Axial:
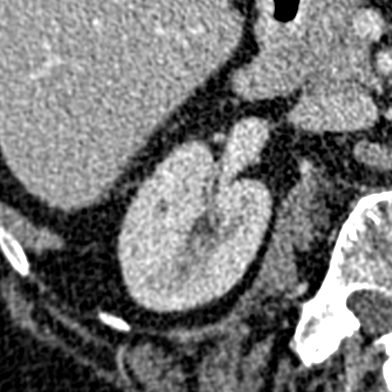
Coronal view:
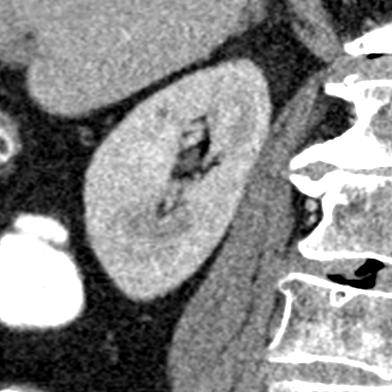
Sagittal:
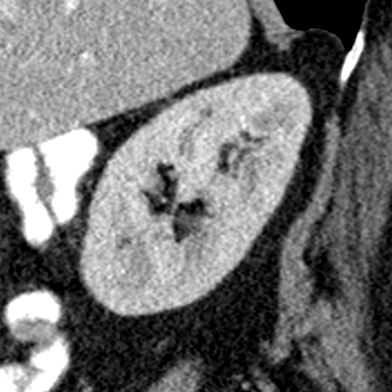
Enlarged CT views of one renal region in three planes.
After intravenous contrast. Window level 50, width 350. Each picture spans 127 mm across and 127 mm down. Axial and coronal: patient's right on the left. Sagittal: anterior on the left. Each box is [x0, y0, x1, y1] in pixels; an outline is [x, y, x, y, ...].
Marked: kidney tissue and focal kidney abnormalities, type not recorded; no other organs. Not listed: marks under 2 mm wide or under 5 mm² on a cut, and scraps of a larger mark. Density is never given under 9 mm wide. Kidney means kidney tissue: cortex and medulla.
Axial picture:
Right kidney tissue: [114, 137, 278, 316], cut through its upper third.
Right renal abnormality, at [156, 199, 169, 216]; smaller than 5 mm in this plane.
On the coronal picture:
Right kidney tissue: [78, 54, 276, 303].
Abnormality of the right kidney, at [156, 106, 170, 121]; under 5 mm on this cut.
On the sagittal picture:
Right kidney tissue: [78, 68, 316, 321].
Abnormality of the right kidney, at [199, 106, 215, 120]; smaller than 5 mm in this plane.
Axial [156, 199, 169, 216], coronal [156, 106, 170, 121] and sagittal [199, 106, 215, 120] show the same abnormality: right kidney, anterolateral part, at the junction of the middle third and upper third, axial size under 5 mm.